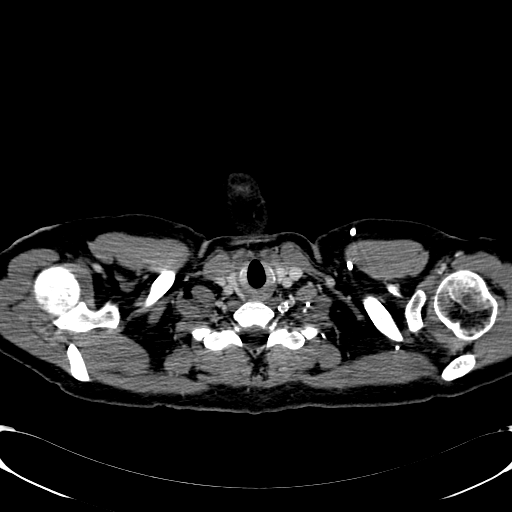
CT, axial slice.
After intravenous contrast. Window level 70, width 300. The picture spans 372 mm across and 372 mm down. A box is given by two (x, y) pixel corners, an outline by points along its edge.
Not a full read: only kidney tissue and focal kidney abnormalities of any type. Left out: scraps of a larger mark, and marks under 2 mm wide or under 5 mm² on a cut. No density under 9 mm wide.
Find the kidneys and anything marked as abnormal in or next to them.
The slice lies above the level of the kidneys, by roughly 23 cm; no kidney tissue is cut.